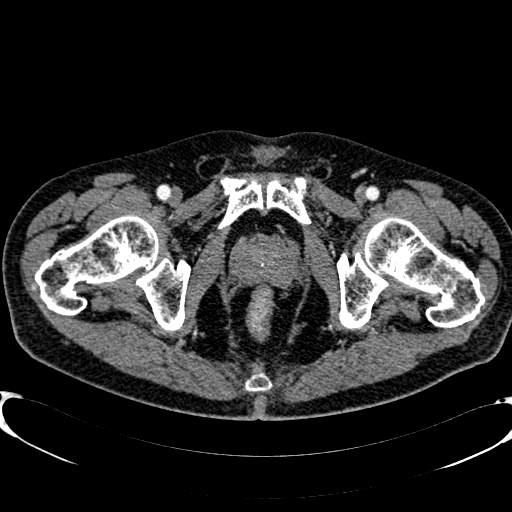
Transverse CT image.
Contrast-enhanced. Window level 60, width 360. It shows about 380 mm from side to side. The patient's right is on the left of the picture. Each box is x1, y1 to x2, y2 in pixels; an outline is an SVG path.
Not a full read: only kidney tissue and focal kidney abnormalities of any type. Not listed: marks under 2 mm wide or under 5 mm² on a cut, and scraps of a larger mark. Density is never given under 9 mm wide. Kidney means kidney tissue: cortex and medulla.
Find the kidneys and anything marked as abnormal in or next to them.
The slice lies below the level of the kidneys, by roughly 21 cm; no kidney tissue is cut.